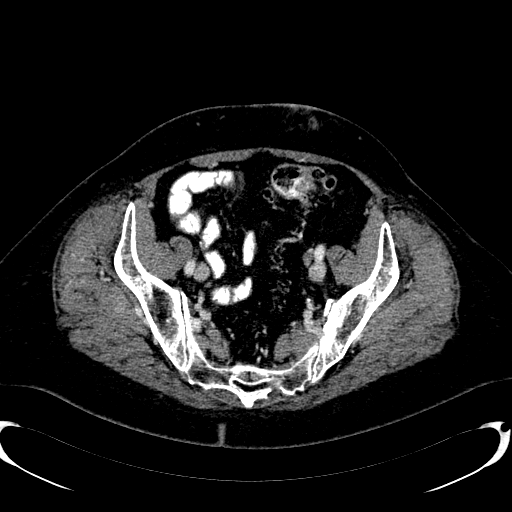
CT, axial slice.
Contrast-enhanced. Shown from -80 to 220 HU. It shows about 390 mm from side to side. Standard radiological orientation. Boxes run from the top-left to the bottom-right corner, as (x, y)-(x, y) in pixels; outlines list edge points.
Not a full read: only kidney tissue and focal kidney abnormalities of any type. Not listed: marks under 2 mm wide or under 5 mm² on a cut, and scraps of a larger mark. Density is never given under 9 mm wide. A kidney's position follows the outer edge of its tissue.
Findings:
This slice is about 10 cm below the level of the kidney and shows no kidney.